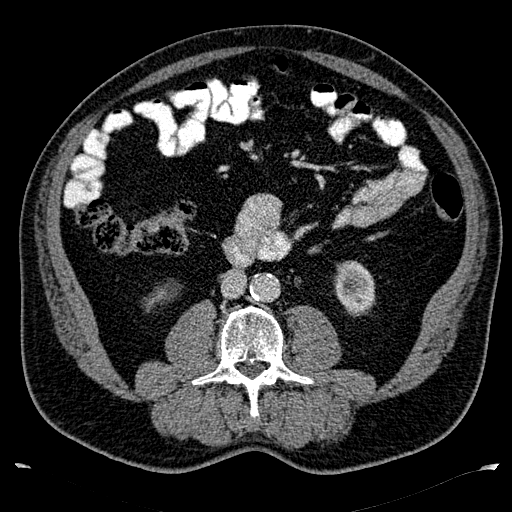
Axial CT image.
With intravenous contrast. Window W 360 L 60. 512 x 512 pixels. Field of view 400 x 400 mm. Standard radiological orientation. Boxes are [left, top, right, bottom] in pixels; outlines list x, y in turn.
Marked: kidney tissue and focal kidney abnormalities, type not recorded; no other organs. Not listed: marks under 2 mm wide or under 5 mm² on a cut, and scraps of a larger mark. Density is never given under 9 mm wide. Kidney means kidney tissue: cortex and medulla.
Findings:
The right renal parenchyma is at [143, 288, 173, 312], cut through its lower pole. Left kidney [332, 259, 377, 318], cut through its lower pole.
The right kidney has a focal abnormality of 20 mm, at [157, 278, 185, 299]; attenuation near -5 HU. Left renal focal abnormality, at [342, 283, 353, 290]; seen only at its margin on this cut.